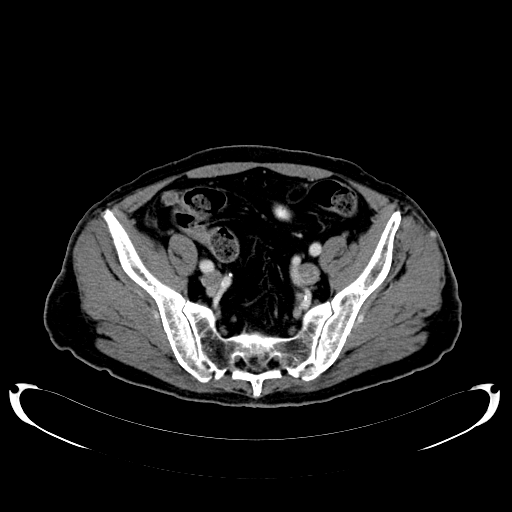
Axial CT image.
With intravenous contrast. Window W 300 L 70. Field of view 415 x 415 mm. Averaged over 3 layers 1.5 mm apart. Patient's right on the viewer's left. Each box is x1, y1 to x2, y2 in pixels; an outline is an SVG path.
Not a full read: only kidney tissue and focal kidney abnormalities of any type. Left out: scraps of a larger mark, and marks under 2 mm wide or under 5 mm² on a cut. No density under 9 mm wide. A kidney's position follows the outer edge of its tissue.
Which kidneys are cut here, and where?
The slice lies below the level of the kidneys, by about 11 cm; no kidney tissue is cut.
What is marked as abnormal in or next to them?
None.